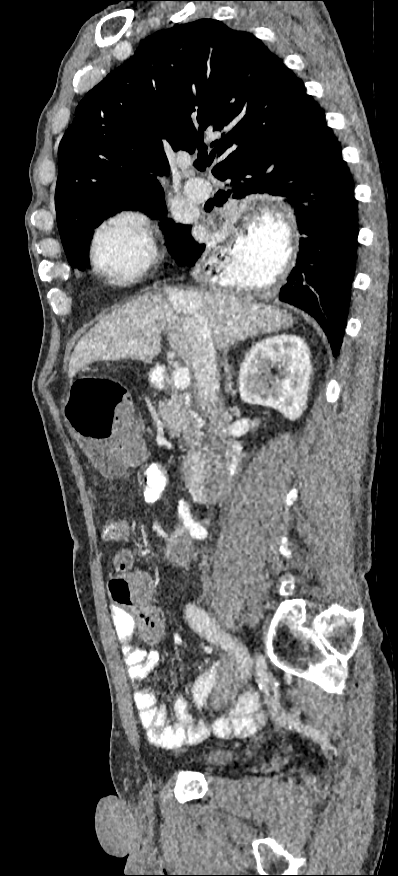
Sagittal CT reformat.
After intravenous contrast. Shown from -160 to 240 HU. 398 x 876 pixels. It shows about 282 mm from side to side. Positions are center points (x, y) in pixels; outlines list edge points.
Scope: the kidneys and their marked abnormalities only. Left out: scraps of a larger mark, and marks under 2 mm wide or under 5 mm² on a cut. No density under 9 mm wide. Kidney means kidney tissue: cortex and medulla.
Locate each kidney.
Right kidney tissue: outline (283, 333) (295, 334) (304, 341) (304, 343) (309, 349) (313, 368) (312, 377) (310, 380) (309, 393) (307, 395) (307, 403) (304, 407) (302, 414) (294, 420) (286, 418) (278, 410) (269, 406) (262, 404) (246, 403) (242, 399) (241, 393) (239, 391) (239, 374) (241, 370) (241, 363) (244, 360) (247, 352) (259, 341).
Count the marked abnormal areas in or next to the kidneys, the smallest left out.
None.
No focal abnormality is marked in the right kidney on this image.